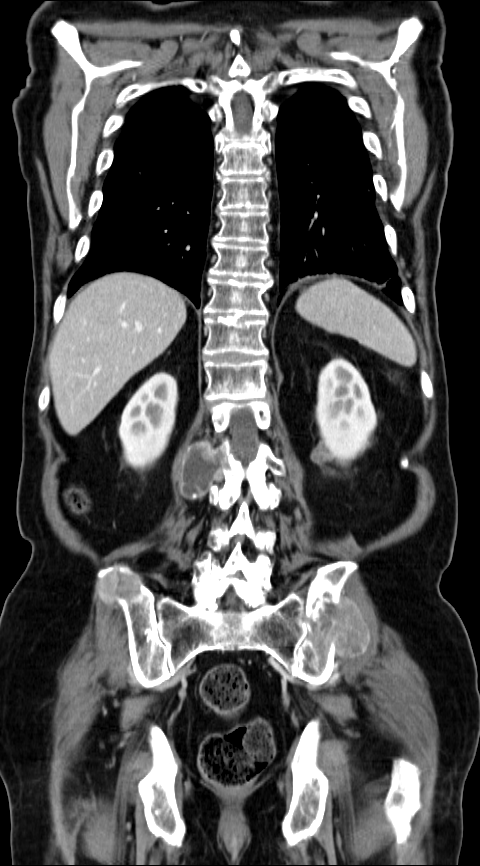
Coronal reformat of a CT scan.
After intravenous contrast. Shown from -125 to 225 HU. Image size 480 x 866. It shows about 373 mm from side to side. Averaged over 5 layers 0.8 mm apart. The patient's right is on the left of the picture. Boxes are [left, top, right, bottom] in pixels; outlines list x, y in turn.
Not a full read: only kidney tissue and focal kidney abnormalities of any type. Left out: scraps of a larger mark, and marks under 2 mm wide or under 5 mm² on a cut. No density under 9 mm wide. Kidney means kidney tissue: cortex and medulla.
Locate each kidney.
Right kidney [117, 370, 180, 471]. Left kidney tissue: outline [332, 359, 346, 359, 352, 363, 360, 372, 367, 384, 370, 392, 371, 401, 377, 414, 377, 424, 374, 432, 370, 436, 371, 441, 360, 451, 360, 453, 350, 463, 338, 463, 334, 461, 332, 458, 333, 455, 329, 453, 326, 444, 327, 443, 324, 441, 320, 432, 319, 425, 316, 420, 319, 375, 320, 372].
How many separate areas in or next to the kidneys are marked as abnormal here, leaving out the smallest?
One.
- Lesion of the left kidney, medial part, 25 by 16 mm, outline [319, 442, 326, 442, 327, 447, 325, 448, 331, 454, 333, 454, 331, 457, 331, 459, 326, 464, 328, 466, 332, 469, 334, 469, 333, 472, 330, 473, 324, 472, 322, 469, 320, 469, 314, 463, 311, 458, 312, 450, 317, 446, 317, 444]; attenuation near 55 HU, lower than the kidney tissue beside it (about 180 HU).
No focal abnormality is marked in the right kidney on this image.